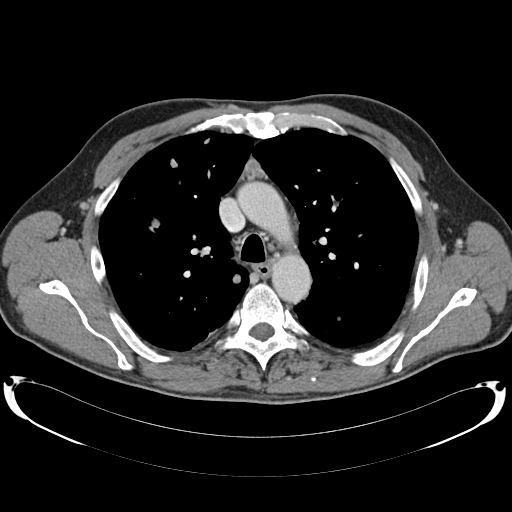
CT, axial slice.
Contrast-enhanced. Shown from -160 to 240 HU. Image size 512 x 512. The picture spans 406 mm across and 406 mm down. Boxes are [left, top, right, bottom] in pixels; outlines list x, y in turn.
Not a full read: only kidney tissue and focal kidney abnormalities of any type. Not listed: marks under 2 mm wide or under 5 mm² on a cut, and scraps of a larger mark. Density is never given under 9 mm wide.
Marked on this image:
The slice lies above the level of the kidneys, by roughly 20 cm; no kidney tissue is cut.